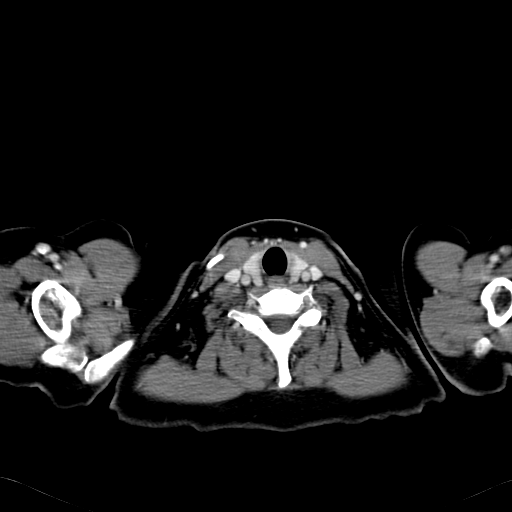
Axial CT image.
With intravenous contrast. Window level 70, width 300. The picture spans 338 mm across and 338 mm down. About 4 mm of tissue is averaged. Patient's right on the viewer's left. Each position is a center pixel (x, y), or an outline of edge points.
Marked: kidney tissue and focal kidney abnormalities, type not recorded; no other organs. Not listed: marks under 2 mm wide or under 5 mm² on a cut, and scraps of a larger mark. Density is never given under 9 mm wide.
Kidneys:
No kidney is on this slice, which lies about 25 cm above the level of the kidneys.